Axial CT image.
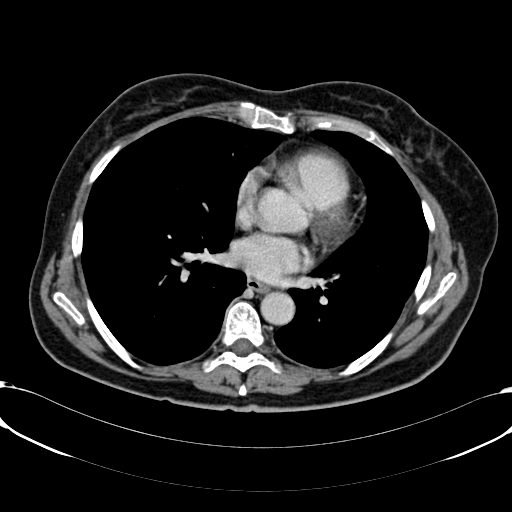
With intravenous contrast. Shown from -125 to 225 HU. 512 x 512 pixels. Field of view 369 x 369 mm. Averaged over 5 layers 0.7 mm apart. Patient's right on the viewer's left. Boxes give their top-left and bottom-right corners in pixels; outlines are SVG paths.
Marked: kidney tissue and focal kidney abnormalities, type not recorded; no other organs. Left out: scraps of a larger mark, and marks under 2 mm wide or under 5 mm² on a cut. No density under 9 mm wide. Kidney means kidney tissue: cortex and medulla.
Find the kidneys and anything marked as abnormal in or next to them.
This slice is roughly 11 cm above the level of the kidneys and shows no kidney.